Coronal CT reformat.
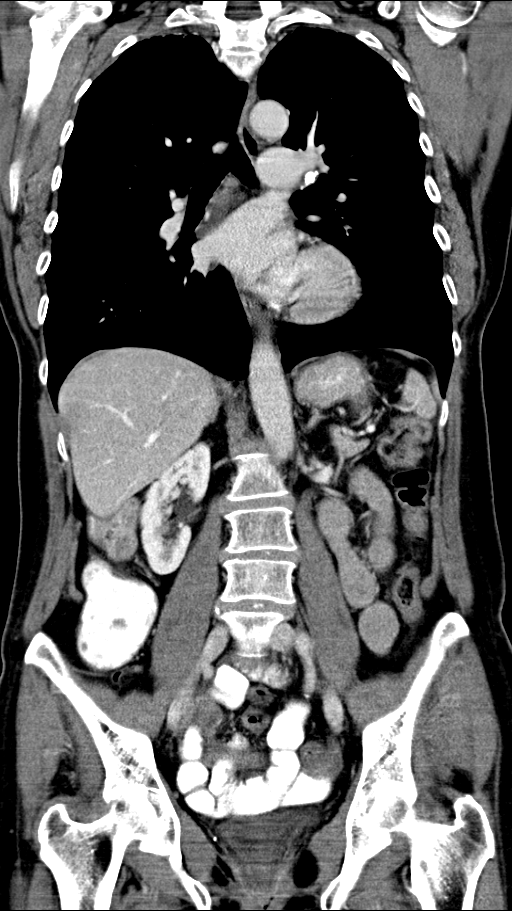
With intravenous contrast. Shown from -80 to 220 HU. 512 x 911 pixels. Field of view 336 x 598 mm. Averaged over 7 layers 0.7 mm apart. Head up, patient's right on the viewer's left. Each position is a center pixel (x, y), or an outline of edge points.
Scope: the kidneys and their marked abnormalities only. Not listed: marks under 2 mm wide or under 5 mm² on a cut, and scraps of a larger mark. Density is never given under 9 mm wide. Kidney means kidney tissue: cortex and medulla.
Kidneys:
Right kidney tissue: outline (200, 443) (204, 443) (210, 450) (211, 466) (207, 489) (201, 499) (193, 498) (188, 488) (180, 482) (173, 490) (171, 494) (171, 504) (168, 507) (164, 523) (172, 529) (178, 529) (181, 526) (189, 526) (191, 531) (191, 540) (181, 565) (169, 574) (159, 575) (152, 569) (147, 562) (147, 554) (142, 543) (143, 530) (140, 523) (145, 496) (149, 487) (157, 478) (173, 463). The left kidney is not seen on this cut.
The right kidney shows no marked focal lesion here.